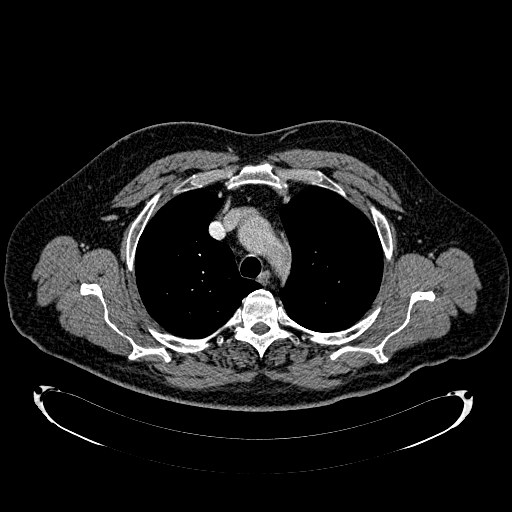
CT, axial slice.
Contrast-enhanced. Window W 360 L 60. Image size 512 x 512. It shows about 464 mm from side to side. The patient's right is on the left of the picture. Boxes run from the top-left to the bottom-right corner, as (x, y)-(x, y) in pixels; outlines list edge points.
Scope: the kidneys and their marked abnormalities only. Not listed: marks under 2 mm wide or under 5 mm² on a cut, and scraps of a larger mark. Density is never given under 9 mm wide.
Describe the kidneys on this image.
This slice is about 23 cm above the level of the kidneys and shows no kidney.